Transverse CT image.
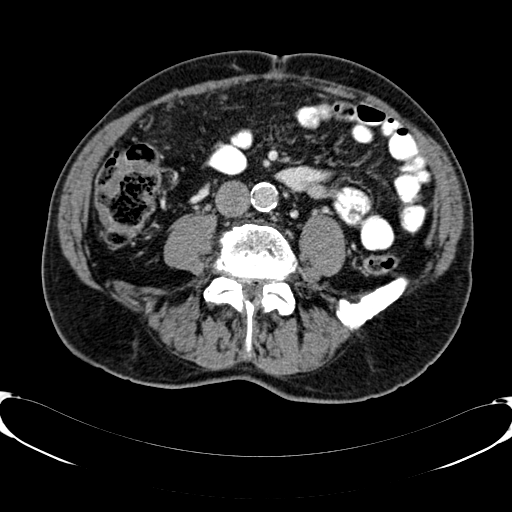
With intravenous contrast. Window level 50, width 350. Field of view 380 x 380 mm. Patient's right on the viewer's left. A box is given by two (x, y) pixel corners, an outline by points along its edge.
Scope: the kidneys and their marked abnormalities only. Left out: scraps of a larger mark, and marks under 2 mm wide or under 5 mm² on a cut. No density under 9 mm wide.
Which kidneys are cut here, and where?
The slice lies below the level of the kidneys, by less than 3 cm; no kidney tissue is cut.
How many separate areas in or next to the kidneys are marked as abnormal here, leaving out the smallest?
None.